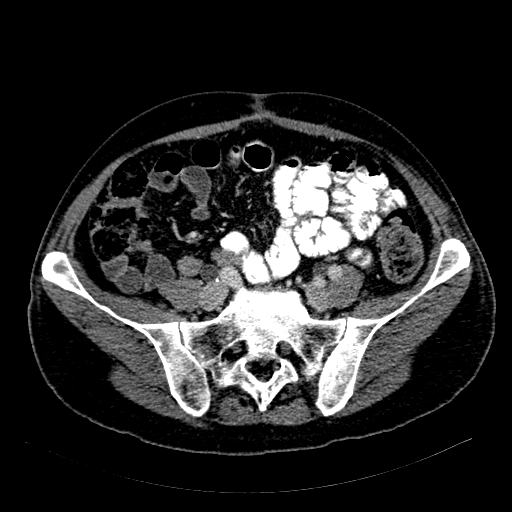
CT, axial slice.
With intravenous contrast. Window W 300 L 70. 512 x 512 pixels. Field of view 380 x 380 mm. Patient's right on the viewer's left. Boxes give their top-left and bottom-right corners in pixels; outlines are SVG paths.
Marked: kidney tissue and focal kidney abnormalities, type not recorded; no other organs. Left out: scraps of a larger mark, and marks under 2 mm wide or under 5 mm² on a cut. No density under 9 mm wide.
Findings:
No kidney is on this slice, which lies about 6 cm below the level of the kidneys.